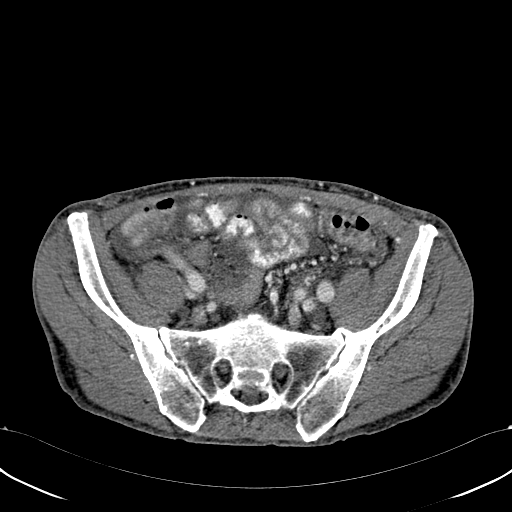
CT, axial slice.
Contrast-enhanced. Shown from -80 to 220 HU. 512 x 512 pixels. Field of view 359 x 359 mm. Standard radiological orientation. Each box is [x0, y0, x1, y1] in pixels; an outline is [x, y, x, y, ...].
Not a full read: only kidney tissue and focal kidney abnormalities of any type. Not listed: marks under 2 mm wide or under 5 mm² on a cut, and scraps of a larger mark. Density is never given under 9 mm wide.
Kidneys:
The slice lies below the level of the kidney, by about 7 cm; no kidney tissue is cut.